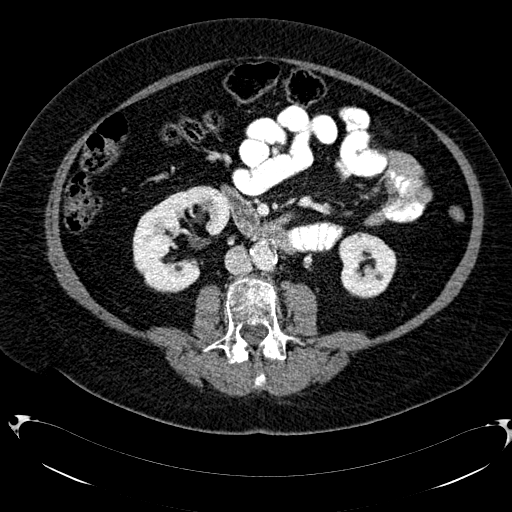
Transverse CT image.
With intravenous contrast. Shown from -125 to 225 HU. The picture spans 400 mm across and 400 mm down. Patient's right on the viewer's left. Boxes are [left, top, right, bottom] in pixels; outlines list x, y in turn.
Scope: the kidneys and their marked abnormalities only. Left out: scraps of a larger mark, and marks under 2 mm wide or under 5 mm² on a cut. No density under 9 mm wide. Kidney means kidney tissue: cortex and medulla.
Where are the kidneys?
Right kidney [131, 184, 232, 293]. Left kidney tissue: [338, 232, 398, 299], at the level of its lower pole.
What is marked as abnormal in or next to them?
Abnormality of the left kidney, at [356, 232, 364, 238]; smaller than 5 mm in this plane.
6 x 5 mm abnormality of the left kidney, posterolateral part, at [375, 273, 384, 281].